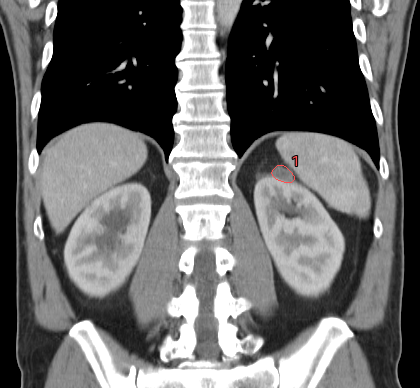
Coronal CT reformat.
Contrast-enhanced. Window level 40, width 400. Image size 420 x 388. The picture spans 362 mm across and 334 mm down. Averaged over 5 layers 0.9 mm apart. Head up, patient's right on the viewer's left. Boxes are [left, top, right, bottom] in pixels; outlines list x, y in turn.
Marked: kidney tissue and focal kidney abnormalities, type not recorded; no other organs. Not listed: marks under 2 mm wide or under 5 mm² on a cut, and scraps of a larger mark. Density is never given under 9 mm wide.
The right renal parenchyma is at [62, 180, 153, 299]. Left kidney tissue: outline [272, 172, 277, 178, 286, 181, 291, 181, 295, 179, 298, 184, 307, 188, 315, 195, 338, 226, 345, 239, 345, 252, 339, 271, 334, 278, 330, 288, 318, 296, 304, 296, 291, 288, 277, 269, 265, 240, 262, 236, 258, 216, 254, 206, 254, 189, 257, 181, 263, 175].
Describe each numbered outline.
1. Abnormality of the left kidney, upper third, 18 x 11 mm, about 30 HU inside, hypodense to the adjacent parenchyma (115 HU).
Marked but not outlined on the picture:
Abnormality of the right kidney, at [84, 201, 94, 210]; seen only at its margin on this cut.